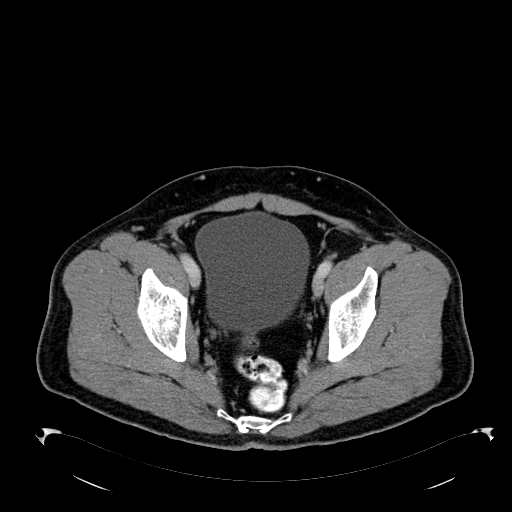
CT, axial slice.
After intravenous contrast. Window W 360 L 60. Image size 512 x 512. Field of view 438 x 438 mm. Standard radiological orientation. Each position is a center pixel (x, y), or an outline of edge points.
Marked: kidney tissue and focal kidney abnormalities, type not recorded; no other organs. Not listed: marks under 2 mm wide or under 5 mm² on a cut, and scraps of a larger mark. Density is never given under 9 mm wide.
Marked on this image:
The slice lies below the level of the kidneys, by roughly 13 cm; no kidney tissue is cut.